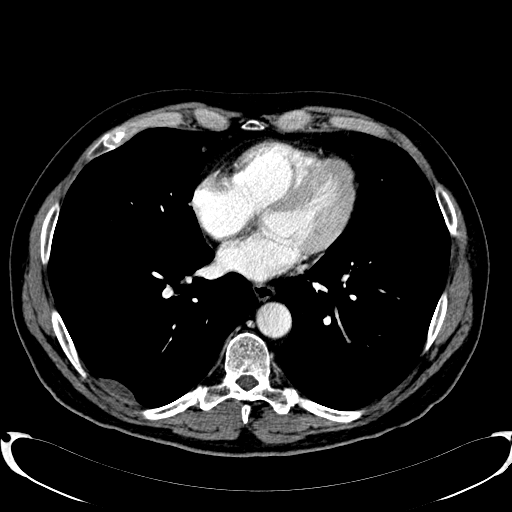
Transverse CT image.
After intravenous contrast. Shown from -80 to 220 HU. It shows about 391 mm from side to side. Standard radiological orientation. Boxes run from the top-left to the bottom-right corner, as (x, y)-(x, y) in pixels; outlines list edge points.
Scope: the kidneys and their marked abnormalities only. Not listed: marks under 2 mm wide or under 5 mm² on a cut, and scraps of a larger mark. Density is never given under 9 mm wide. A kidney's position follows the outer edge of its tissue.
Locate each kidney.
This slice is about 12 cm above the level of the kidney and shows no kidney.
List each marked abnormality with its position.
None.